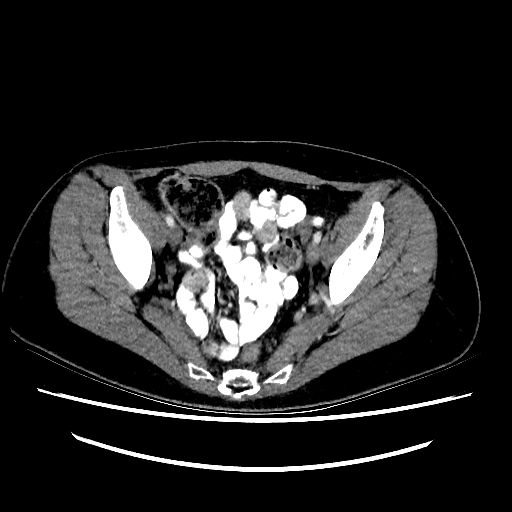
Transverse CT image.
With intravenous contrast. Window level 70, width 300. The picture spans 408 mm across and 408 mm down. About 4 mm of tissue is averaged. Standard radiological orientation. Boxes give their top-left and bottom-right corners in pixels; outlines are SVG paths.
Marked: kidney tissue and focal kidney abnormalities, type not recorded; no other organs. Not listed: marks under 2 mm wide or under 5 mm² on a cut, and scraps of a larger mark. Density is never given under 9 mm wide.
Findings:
This slice is roughly 14 cm below the level of the kidneys and shows no kidney.